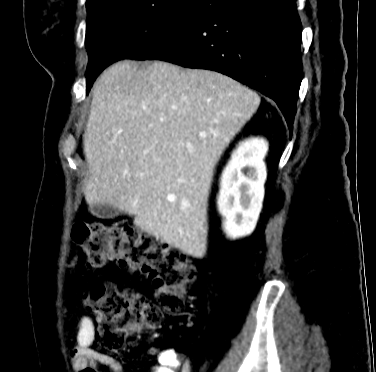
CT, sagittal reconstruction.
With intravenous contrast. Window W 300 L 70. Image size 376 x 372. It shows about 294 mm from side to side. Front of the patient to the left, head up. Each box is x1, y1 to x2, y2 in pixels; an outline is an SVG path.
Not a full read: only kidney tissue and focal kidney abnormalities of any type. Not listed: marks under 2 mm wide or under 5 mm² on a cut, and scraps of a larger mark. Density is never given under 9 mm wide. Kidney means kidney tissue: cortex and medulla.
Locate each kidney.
The right renal parenchyma is at x1=217 y1=138 x2=269 y2=239.
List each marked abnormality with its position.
Focal abnormality of the right kidney, 7 x 6 mm, at x1=240 y1=166 x2=251 y2=175.